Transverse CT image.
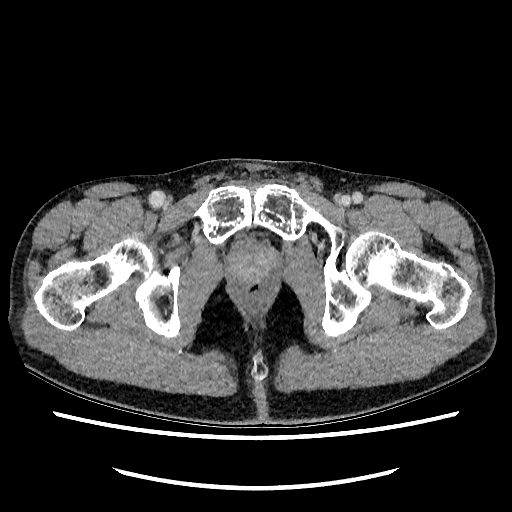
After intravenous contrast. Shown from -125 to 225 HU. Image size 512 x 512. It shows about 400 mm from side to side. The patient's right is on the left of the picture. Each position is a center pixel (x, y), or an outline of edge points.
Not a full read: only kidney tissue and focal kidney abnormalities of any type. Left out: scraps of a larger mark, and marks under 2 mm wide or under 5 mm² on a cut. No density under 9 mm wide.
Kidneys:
This slice is about 21 cm below the level of the kidneys and shows no kidney.